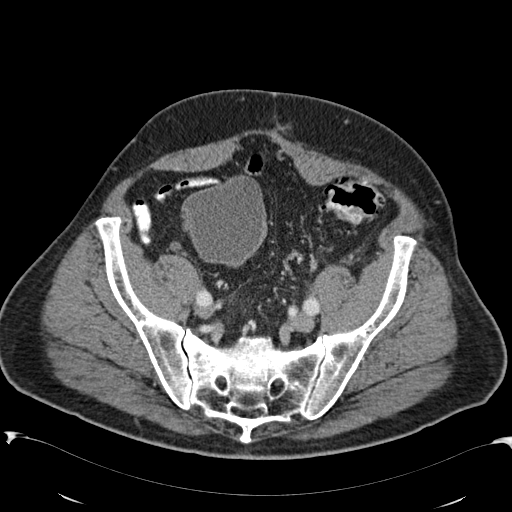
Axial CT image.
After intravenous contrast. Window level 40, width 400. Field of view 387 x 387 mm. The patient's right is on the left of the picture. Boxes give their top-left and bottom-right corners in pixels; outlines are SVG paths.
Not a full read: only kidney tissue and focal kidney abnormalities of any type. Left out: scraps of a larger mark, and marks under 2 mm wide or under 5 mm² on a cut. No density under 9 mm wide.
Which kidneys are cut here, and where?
The slice lies below the level of the kidneys, by roughly 10 cm; no kidney tissue is cut.
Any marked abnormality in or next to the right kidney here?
No.
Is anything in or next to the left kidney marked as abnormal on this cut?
No.